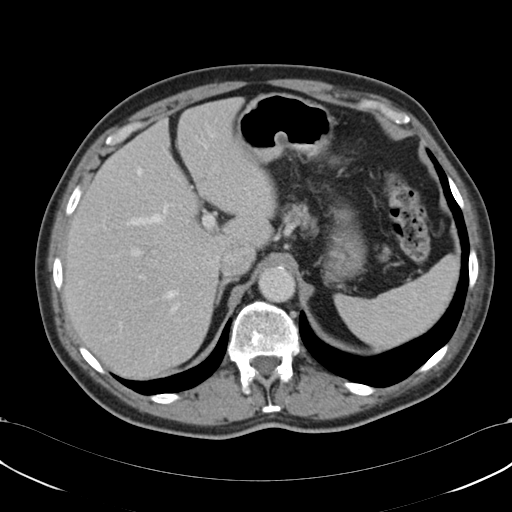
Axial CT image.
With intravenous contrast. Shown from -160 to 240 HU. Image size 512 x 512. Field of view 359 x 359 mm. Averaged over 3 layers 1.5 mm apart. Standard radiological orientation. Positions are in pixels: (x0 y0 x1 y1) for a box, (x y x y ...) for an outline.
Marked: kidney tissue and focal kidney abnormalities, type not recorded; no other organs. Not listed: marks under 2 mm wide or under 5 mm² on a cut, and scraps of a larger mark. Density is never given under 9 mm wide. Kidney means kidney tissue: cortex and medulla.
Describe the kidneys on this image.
This slice is less than 3 cm above the level of the kidneys and shows no kidney.